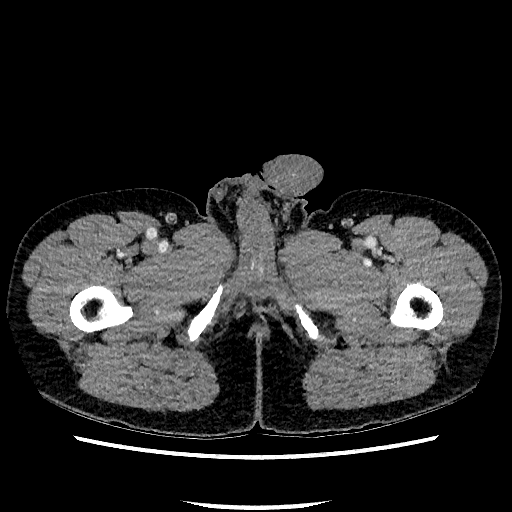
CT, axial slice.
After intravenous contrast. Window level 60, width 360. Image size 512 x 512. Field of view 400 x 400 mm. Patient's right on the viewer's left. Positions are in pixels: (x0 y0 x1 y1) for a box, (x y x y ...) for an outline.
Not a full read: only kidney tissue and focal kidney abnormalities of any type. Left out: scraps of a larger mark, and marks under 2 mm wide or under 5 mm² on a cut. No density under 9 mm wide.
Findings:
This slice is roughly 27 cm below the level of the kidneys and shows no kidney.